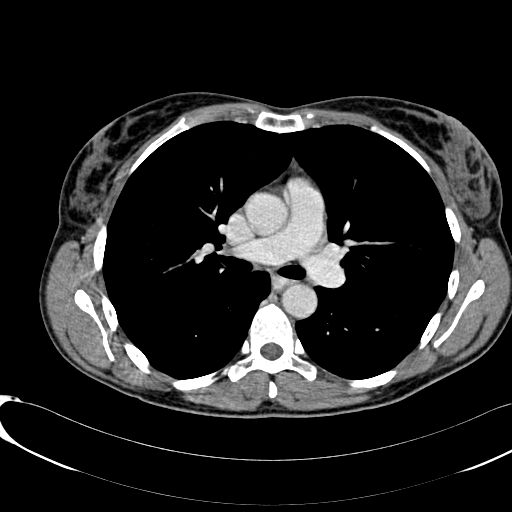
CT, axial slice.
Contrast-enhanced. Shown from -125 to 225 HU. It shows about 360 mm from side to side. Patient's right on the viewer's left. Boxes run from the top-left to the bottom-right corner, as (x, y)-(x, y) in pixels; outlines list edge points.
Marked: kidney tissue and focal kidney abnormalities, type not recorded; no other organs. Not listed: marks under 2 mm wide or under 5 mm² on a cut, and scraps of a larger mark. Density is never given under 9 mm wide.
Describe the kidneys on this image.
This slice is roughly 13 cm above the level of the kidneys and shows no kidney.